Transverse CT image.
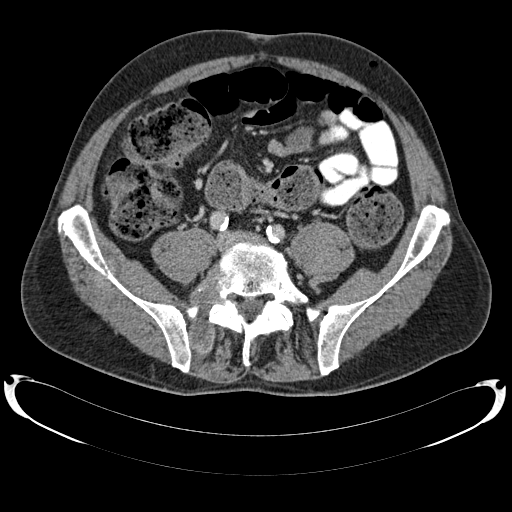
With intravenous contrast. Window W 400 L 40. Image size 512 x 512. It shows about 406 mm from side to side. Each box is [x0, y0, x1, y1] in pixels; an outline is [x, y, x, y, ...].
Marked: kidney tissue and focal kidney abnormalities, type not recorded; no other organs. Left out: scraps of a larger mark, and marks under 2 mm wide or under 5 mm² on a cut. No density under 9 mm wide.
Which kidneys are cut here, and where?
The slice lies below the level of the kidneys, by roughly 5 cm; no kidney tissue is cut.
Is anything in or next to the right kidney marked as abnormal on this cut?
No.
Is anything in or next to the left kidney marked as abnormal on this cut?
No.